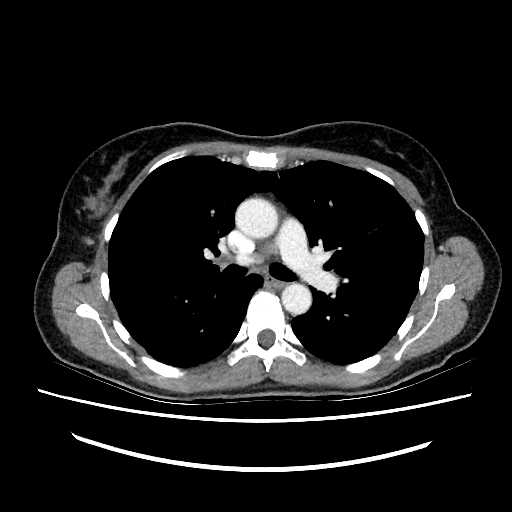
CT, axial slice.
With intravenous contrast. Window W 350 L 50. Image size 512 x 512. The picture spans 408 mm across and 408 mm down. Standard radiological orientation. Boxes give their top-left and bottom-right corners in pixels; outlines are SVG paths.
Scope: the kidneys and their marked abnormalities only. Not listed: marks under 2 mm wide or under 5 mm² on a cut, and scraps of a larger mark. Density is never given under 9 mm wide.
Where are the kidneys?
This slice is roughly 15 cm above the level of the kidneys and shows no kidney.
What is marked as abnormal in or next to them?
None.